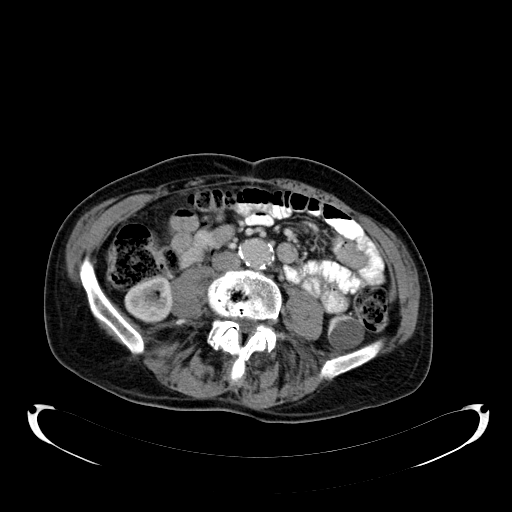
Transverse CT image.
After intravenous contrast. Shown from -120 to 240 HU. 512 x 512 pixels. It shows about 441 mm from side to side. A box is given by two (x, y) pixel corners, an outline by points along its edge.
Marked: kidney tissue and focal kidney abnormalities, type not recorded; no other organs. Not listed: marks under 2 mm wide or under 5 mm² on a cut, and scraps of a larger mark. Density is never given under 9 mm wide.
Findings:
Right kidney tissue: outline (156, 276) (166, 277) (170, 282) (173, 301) (172, 311) (168, 314) (168, 316) (163, 322) (156, 324) (147, 324) (144, 323) (142, 320) (131, 315) (125, 308) (125, 296) (128, 294) (129, 290) (136, 284); the slice crosses its lower pole. Left kidney tissue: outline (340, 316) (348, 316) (349, 319) (342, 321) (329, 332) (329, 326) (331, 319) (333, 317) (339, 317), cut through its lower pole.
Focal lesion of the left kidney, 33 by 25 mm, at (328, 317)-(366, 351); average density 15 HU, near water density.
No focal abnormality is marked in the right kidney on this image.